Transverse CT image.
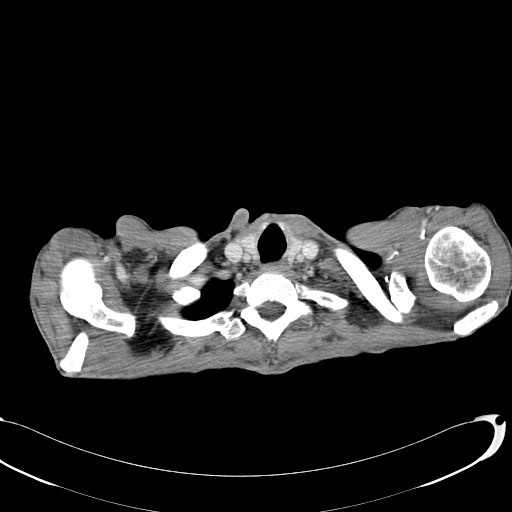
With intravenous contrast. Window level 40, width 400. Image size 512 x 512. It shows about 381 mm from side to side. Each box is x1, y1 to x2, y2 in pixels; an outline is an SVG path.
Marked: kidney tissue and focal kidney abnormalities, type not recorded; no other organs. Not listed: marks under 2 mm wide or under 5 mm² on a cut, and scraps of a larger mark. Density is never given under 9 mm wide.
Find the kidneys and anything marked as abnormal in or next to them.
No kidney is on this slice, which lies roughly 33 cm above the level of the kidney.